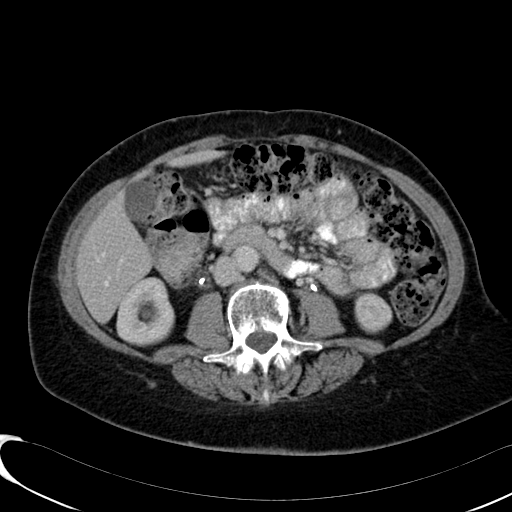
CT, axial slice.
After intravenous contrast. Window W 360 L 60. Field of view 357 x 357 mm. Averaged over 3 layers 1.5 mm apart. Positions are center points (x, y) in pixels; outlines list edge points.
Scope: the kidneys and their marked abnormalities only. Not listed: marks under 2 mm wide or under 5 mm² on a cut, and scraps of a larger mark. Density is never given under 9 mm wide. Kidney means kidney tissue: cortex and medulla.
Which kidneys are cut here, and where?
Right kidney tissue: outline (148, 277) (156, 277) (157, 279) (160, 279) (165, 285) (166, 292) (168, 293) (169, 303) (171, 304) (174, 310) (173, 327) (165, 338) (156, 341) (155, 343) (129, 343) (128, 341) (123, 340) (121, 337) (119, 337) (117, 332) (117, 319) (120, 305) (121, 302) (125, 299) (126, 295) (137, 284) (140, 283) (142, 280) (147, 279), cut through its lower pole. Left kidney tissue: outline (364, 294) (373, 294) (381, 298) (385, 303) (389, 305) (390, 310) (392, 311) (392, 320) (390, 321) (390, 323) (386, 327) (382, 328) (379, 331) (375, 331) (374, 333) (364, 330) (360, 326) (356, 318) (356, 300) (360, 295), cut through its lower pole.
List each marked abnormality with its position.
No lesion is recorded in either kidney on this cut.